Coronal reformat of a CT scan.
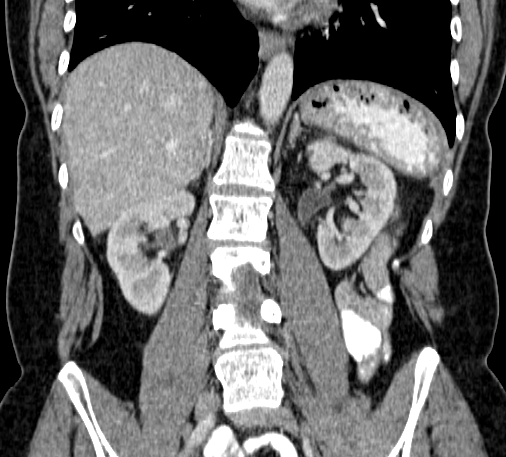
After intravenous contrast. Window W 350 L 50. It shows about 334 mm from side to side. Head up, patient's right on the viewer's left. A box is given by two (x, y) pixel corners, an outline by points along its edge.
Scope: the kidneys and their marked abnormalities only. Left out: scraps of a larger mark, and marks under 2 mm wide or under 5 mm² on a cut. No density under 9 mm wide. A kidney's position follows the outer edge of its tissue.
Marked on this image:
Right kidney (104, 189)-(197, 316). Left kidney tissue: (306, 139)-(398, 272).
No focal abnormality is marked in either kidney on this image.